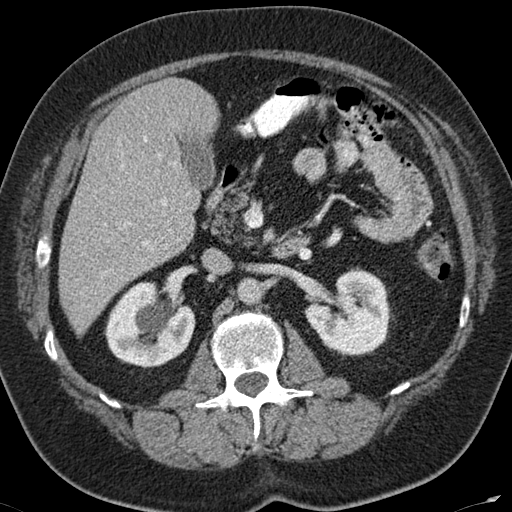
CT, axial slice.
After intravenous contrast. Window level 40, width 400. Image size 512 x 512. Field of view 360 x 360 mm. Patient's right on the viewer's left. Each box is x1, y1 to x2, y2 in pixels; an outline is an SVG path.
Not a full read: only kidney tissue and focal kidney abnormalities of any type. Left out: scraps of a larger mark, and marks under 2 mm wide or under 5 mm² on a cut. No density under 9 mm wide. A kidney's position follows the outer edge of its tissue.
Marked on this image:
The right renal parenchyma is at x1=105 y1=281 x2=197 y2=368; the slice crosses its middle third. Left kidney x1=304 y1=268 x2=392 y2=356; the slice crosses its middle third.
The left kidney shows no marked lesion here.